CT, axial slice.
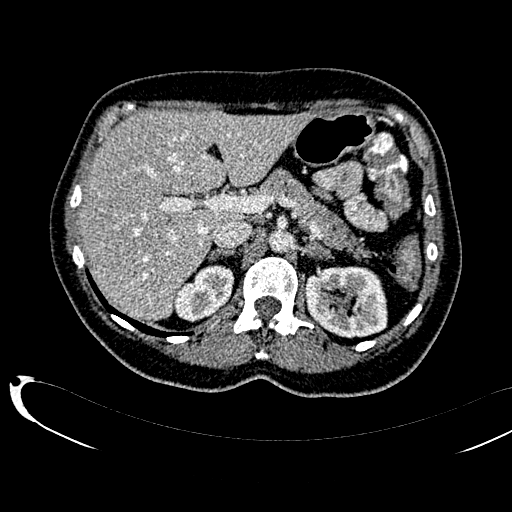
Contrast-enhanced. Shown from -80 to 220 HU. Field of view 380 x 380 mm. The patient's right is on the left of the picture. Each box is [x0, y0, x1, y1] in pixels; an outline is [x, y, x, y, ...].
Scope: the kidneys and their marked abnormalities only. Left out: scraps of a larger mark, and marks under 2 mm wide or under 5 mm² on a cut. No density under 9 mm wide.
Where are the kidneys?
The right renal parenchyma is at [175, 265, 235, 323], cut through its upper pole. The left renal parenchyma is at [305, 266, 388, 340], at the level of its upper pole.
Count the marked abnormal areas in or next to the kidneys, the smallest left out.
None.
No focal lesion is recorded in either kidney on this cut.